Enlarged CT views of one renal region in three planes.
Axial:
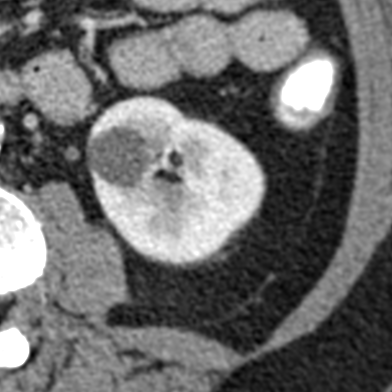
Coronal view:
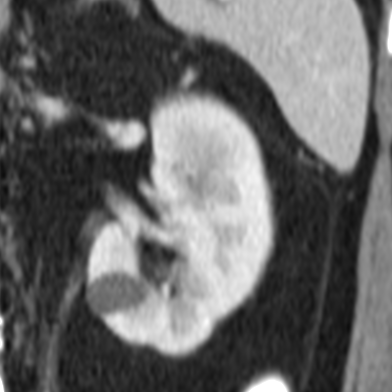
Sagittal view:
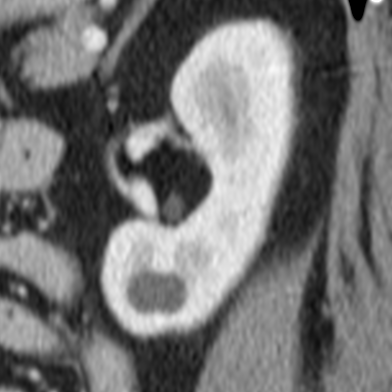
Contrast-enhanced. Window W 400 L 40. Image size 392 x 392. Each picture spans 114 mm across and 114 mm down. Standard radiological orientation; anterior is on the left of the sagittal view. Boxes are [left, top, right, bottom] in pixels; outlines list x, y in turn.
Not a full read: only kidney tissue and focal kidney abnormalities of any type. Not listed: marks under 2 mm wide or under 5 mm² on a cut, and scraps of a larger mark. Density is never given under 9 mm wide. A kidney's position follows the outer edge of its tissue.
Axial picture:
Left kidney tissue: outline [132, 98, 159, 98, 169, 103, 187, 118, 194, 118, 229, 134, 241, 144, 244, 144, 260, 165, 260, 170, 265, 178, 263, 198, 252, 218, 243, 224, 219, 249, 201, 259, 193, 262, 161, 262, 153, 257, 145, 257, 119, 233, 101, 207, 96, 187, 91, 177, 91, 170, 94, 169, 100, 177, 115, 185, 131, 188, 142, 178, 142, 173, 152, 160, 152, 156, 147, 148, 147, 141, 135, 129, 127, 126, 113, 126, 96, 138, 92, 136, 96, 121, 107, 108, 114, 103], at the level of its lower pole.
19 by 18 mm focal abnormality of the left kidney, medial part, at [84, 124, 154, 190]; attenuation near 15 HU, near water density, lower than the kidney tissue beside it (about 145 HU).
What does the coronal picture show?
Left kidney tissue: outline [205, 96, 225, 103, 245, 123, 258, 141, 271, 192, 273, 225, 269, 256, 257, 285, 247, 300, 234, 310, 205, 343, 198, 348, 179, 356, 168, 356, 158, 350, 133, 349, 117, 337, 102, 316, 104, 314, 123, 313, 139, 307, 146, 301, 149, 294, 150, 290, 147, 284, 127, 271, 102, 273, 93, 281, 89, 281, 88, 259, 96, 244, 98, 235, 104, 227, 116, 223, 127, 223, 137, 250, 140, 269, 149, 278, 149, 281, 165, 288, 172, 297, 176, 295, 182, 274, 185, 245, 167, 236, 150, 234, 146, 229, 147, 223, 155, 223, 160, 218, 157, 192, 153, 182, 151, 165, 153, 156, 151, 124, 160, 103, 179, 97].
18 by 13 mm focal abnormality of the left kidney, medial lower pole, at [85, 269, 152, 316].
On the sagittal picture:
Left kidney tissue: [97, 15, 297, 342].
18 by 16 mm focal abnormality of the left kidney, lower pole, at [123, 265, 187, 316].
The focal abnormality at [84, 124, 154, 190] (axial), [85, 269, 152, 316] (coronal) and [123, 265, 187, 316] (sagittal) is one and the same: left kidney, medial lower pole, transverse 19 mm, AP 18 mm, craniocaudal 14 mm.